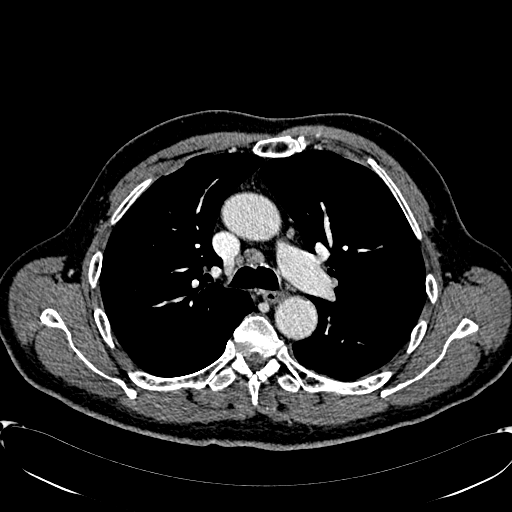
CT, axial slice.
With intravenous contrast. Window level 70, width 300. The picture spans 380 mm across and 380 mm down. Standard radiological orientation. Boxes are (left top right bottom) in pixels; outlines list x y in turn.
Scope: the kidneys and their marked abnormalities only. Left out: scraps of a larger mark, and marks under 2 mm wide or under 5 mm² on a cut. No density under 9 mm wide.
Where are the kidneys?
The slice lies above the level of the kidney, by roughly 17 cm; no kidney tissue is cut.
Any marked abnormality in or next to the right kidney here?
No.
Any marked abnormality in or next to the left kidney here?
No.